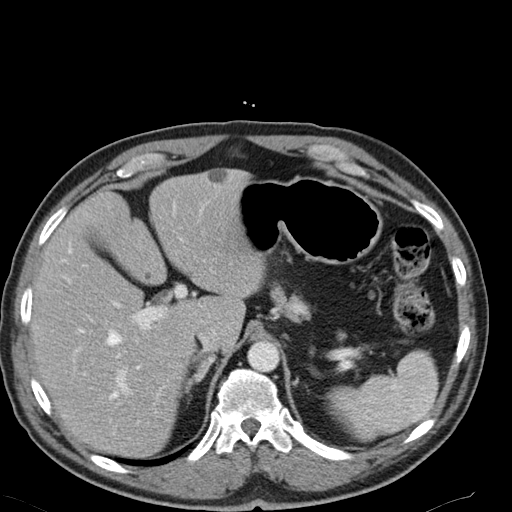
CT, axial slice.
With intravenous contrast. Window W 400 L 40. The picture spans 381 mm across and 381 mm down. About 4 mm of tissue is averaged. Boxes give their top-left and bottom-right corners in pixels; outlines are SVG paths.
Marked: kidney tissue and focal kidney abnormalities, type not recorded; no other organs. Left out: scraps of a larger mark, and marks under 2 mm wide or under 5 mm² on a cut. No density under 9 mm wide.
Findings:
No kidney is on this slice, which lies less than 3 cm above the level of the kidneys.